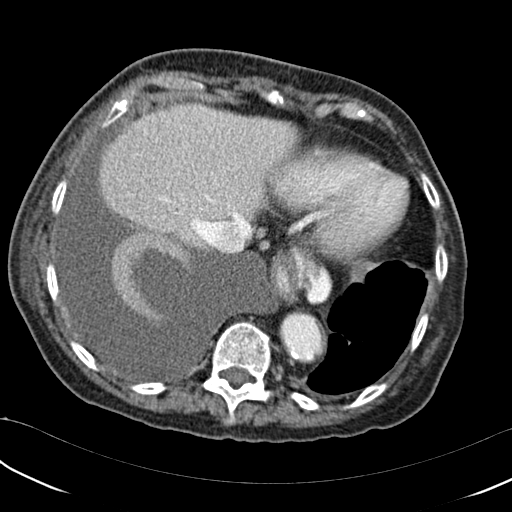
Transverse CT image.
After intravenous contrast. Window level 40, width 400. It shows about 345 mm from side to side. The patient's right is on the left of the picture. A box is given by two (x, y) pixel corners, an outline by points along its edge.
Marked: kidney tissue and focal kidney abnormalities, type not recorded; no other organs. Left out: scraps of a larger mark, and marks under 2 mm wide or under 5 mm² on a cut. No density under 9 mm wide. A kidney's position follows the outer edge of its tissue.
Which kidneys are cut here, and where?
No kidney is on this slice, which lies roughly 3 cm above the level of the kidney.
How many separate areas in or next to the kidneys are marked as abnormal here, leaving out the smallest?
None.